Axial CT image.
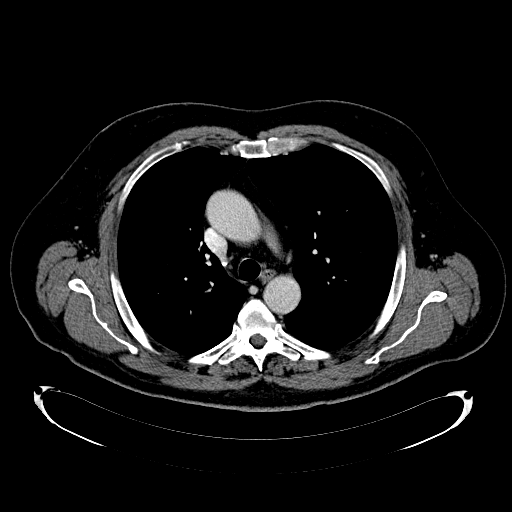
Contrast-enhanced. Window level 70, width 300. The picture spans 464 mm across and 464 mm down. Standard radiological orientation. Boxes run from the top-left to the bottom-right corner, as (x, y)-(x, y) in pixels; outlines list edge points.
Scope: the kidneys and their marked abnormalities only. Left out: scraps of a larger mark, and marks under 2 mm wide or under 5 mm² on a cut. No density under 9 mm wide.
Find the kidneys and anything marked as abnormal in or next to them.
The slice lies above the level of the kidneys, by roughly 19 cm; no kidney tissue is cut.